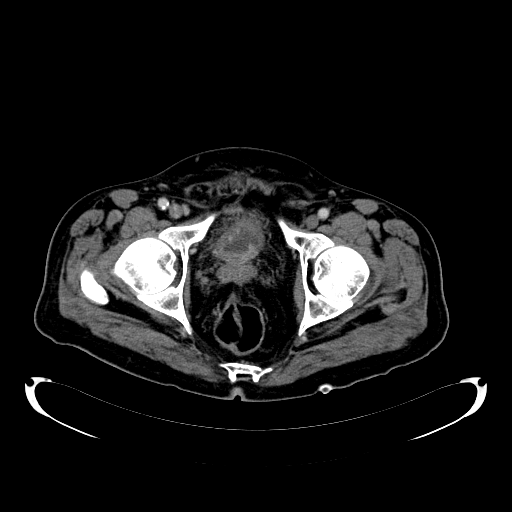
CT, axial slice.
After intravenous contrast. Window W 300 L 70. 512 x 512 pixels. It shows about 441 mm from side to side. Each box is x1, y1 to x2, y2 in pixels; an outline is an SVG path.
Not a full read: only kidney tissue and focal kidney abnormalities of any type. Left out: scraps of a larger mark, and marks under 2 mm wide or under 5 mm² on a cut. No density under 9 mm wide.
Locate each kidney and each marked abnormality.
This slice is about 12 cm below the level of the kidneys and shows no kidney.